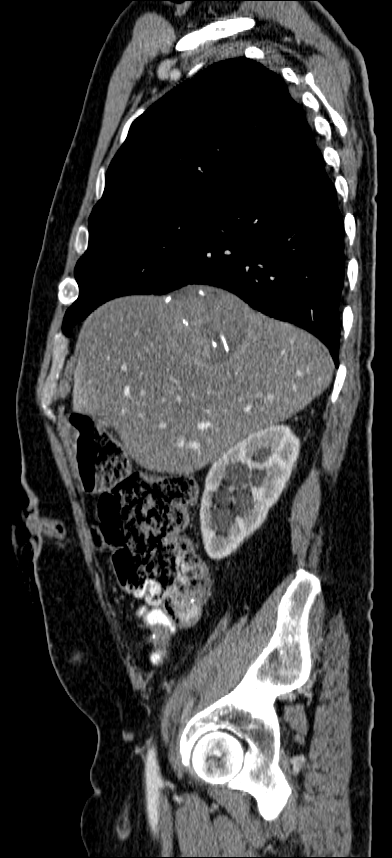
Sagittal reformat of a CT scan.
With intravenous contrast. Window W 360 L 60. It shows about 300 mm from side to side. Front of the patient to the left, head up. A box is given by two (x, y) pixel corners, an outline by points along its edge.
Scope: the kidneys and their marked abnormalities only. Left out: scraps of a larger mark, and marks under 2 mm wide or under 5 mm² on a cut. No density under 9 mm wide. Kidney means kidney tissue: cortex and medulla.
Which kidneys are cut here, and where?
Right kidney tissue: outline (274, 425) (286, 425) (299, 439) (299, 452) (297, 454) (297, 460) (293, 466) (291, 476) (283, 489) (282, 495) (269, 509) (269, 511) (266, 514) (266, 519) (261, 526) (247, 537) (237, 549) (227, 558) (224, 558) (222, 560) (214, 560) (210, 558) (206, 552) (200, 523) (200, 507) (202, 503) (202, 496) (206, 485) (206, 476) (210, 471) (211, 464) (215, 460) (217, 460) (232, 445) (238, 443) (250, 433) (253, 433) (254, 431) (258, 431) (260, 429) (264, 429) (266, 427) (272, 427).
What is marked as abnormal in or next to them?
No lesion is recorded in the right kidney on this cut.